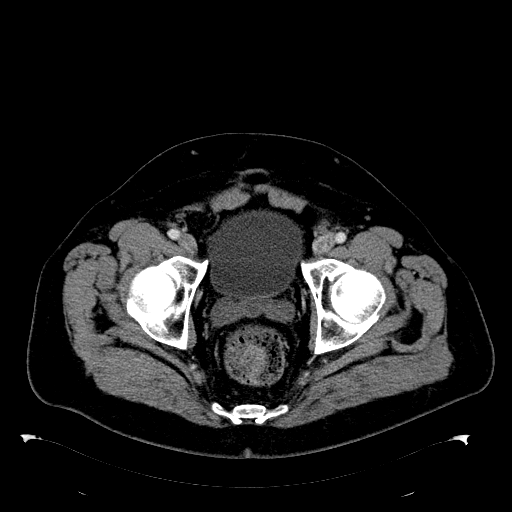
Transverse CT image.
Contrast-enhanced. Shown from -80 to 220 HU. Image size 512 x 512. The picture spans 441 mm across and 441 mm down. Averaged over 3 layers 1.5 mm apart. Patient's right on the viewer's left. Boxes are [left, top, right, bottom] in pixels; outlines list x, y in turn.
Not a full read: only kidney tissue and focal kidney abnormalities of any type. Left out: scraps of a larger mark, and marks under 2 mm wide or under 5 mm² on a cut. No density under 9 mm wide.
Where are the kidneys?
This slice is about 17 cm below the level of the kidneys and shows no kidney.
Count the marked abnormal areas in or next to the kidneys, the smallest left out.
None.